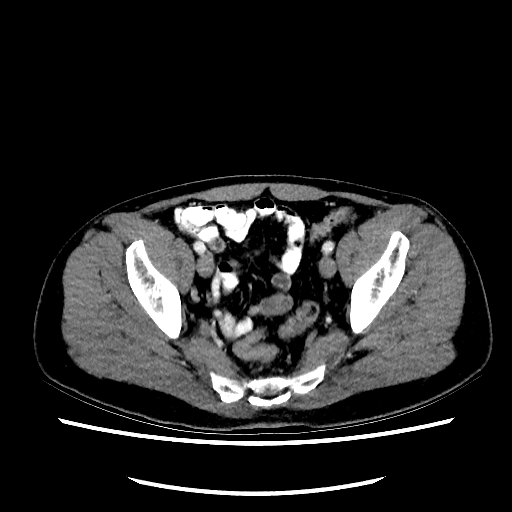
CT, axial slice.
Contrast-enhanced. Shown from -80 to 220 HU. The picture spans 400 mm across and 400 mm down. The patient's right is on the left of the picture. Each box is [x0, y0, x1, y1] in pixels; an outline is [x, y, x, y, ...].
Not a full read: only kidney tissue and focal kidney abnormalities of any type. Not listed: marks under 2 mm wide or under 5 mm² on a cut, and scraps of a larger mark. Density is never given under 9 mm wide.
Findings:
The slice lies below the level of the kidneys, by roughly 13 cm; no kidney tissue is cut.